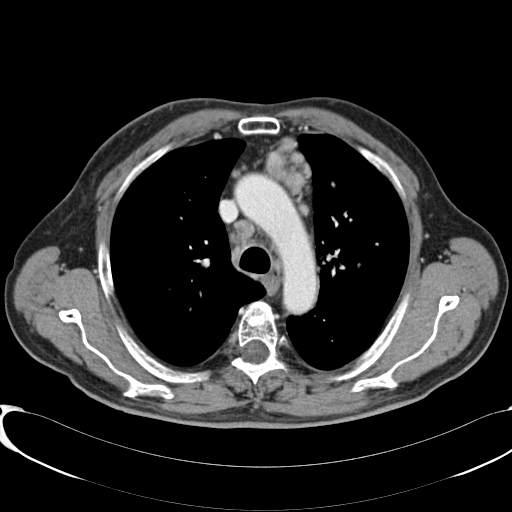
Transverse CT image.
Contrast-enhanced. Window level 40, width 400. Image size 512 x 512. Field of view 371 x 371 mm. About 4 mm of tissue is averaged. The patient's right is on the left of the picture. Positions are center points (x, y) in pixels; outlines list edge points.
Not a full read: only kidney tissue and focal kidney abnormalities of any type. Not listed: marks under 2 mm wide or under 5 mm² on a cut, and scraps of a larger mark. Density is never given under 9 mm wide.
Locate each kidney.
No kidney is on this slice, which lies roughly 18 cm above the level of the kidneys.
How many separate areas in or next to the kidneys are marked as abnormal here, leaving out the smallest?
None.